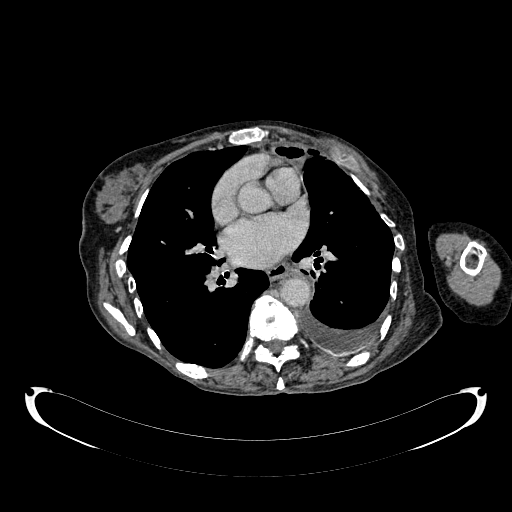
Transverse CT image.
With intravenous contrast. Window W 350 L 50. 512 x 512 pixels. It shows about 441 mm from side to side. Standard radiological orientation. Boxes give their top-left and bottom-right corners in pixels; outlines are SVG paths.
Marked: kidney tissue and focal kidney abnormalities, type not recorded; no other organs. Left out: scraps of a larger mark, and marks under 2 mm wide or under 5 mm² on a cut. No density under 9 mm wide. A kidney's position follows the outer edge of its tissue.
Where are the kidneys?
This slice is roughly 9 cm above the level of the kidneys and shows no kidney.
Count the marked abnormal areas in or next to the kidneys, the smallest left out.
None.